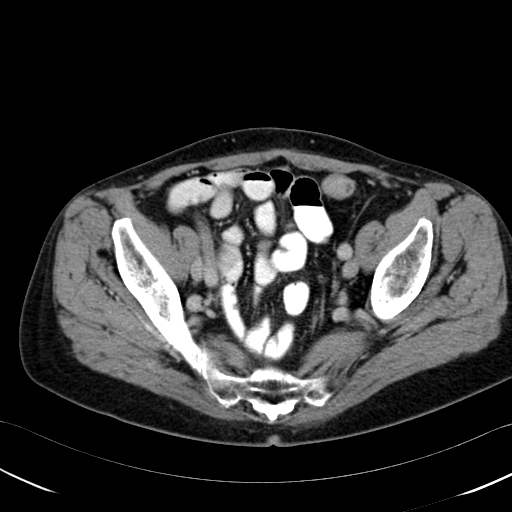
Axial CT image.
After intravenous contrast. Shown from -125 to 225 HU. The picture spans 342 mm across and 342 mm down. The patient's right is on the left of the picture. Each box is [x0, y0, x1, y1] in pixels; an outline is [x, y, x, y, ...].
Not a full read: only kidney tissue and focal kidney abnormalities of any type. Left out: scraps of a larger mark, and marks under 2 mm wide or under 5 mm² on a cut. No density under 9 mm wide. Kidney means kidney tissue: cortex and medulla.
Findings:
No kidney is on this slice, which lies roughly 9 cm below the level of the kidneys.